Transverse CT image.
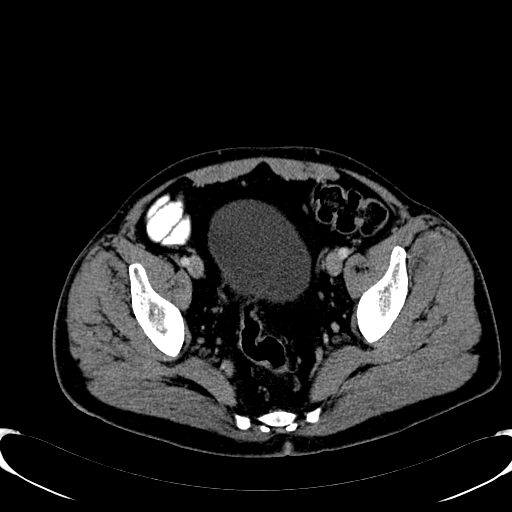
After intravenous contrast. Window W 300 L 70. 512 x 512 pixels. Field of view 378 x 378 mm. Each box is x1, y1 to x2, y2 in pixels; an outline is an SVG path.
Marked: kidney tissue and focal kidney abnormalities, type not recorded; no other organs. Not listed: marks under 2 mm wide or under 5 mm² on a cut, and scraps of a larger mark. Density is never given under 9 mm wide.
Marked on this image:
No kidney is on this slice, which lies about 10 cm below the level of the kidney.